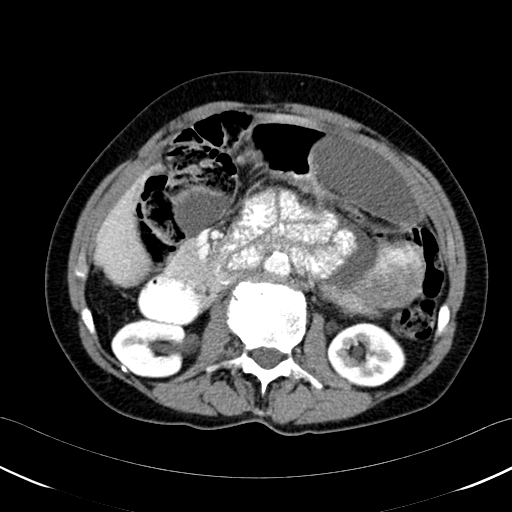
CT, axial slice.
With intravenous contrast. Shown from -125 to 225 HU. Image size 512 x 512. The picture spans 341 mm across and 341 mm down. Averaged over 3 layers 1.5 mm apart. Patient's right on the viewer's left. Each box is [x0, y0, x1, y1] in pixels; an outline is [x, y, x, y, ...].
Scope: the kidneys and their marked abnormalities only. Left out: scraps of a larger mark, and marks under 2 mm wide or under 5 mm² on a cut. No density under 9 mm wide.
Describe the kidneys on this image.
The right renal parenchyma is at [109, 319, 185, 379]. Left kidney tissue: [326, 322, 406, 388]; the slice crosses its lower pole.
No focal abnormality is marked in either kidney on this image.